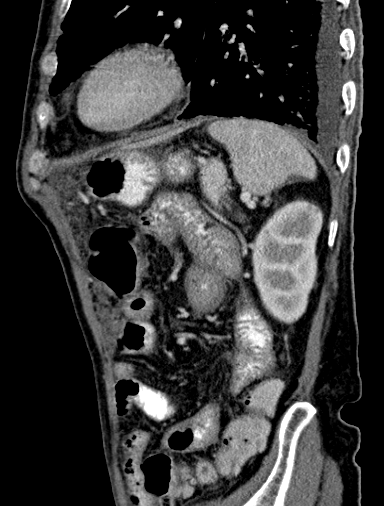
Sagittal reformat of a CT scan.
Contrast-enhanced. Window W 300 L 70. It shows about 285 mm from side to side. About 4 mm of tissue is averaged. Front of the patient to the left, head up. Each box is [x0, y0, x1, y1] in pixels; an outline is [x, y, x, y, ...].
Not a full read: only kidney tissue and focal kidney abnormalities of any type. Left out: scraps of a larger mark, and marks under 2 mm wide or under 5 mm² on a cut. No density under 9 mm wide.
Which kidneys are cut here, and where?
Left kidney tissue: outline [294, 201, 306, 202, 316, 205, 319, 208, 318, 210, 322, 212, 323, 228, 319, 234, 316, 246, 316, 281, 309, 296, 306, 310, 298, 321, 292, 324, 285, 324, 274, 319, 266, 311, 261, 301, 257, 287, 254, 282, 252, 244, 271, 214, 278, 207].
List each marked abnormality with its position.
Left renal focal lesion, at [314, 209, 321, 214]; seen only at its margin on this cut.